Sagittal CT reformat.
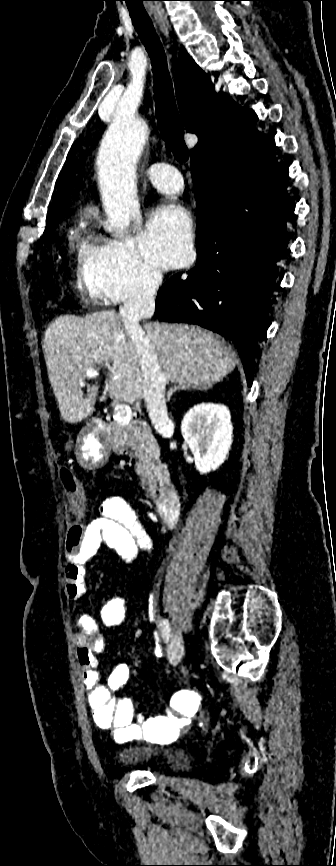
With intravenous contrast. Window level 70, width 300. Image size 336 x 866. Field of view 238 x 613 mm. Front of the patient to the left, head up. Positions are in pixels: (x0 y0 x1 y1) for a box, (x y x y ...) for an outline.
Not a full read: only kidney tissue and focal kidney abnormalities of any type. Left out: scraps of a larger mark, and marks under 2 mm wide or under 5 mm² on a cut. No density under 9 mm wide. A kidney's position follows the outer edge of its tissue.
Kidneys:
Right kidney tissue: (179 400 235 477).
No lesion is recorded in the right kidney on this cut.